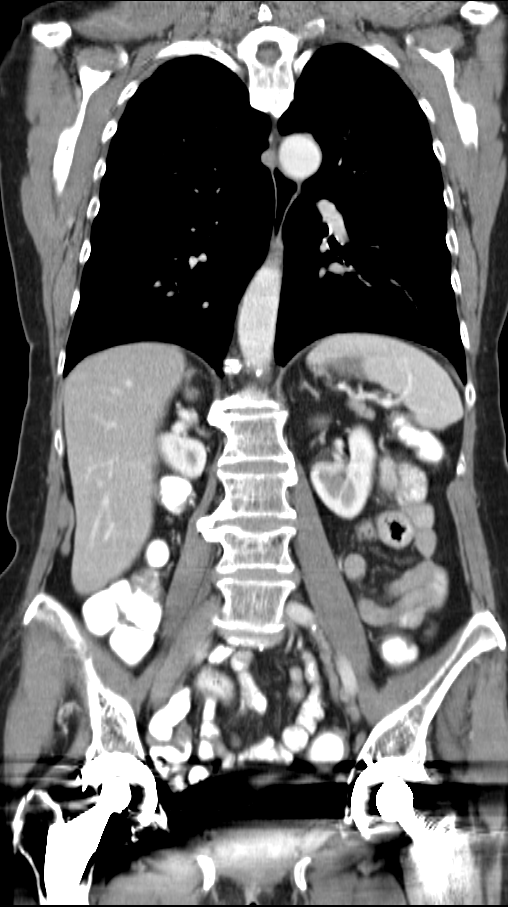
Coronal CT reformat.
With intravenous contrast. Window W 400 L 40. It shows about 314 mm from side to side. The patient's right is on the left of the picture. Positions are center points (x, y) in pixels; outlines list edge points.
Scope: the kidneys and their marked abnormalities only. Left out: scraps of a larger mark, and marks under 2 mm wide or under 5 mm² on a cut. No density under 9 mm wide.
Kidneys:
Right kidney tissue: outline (165, 433) (179, 433) (188, 439) (198, 441) (202, 444) (206, 450) (206, 464) (203, 471) (198, 477) (188, 479) (169, 463) (163, 449) (165, 442) (163, 435). Left kidney tissue: outline (356, 429) (364, 430) (370, 436) (374, 446) (375, 457) (372, 471) (372, 481) (368, 496) (359, 514) (352, 519) (344, 519) (331, 510) (318, 495) (311, 480) (310, 471) (315, 462) (344, 462) (347, 464) (350, 461) (351, 457) (349, 449) (349, 436) (351, 432).
No abnormality is recorded in either kidney on this cut.